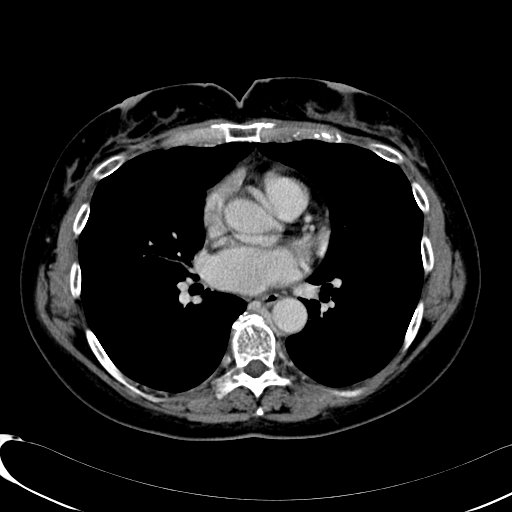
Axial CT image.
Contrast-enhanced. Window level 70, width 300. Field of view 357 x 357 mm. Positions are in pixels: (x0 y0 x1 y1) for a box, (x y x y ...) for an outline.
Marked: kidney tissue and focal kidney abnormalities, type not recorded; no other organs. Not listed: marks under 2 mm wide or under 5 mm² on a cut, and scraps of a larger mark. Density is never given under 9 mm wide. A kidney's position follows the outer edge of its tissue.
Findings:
No kidney is on this slice, which lies roughly 12 cm above the level of the kidneys.